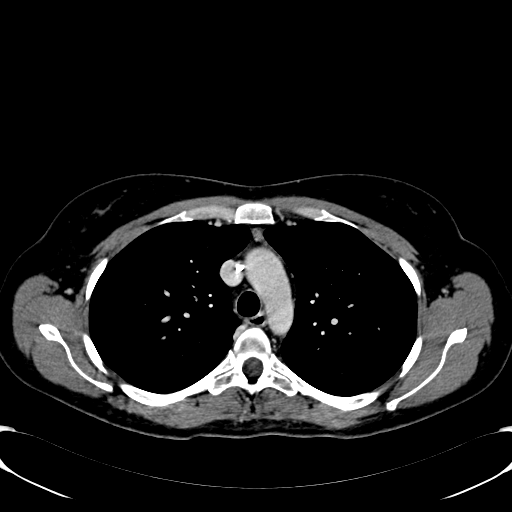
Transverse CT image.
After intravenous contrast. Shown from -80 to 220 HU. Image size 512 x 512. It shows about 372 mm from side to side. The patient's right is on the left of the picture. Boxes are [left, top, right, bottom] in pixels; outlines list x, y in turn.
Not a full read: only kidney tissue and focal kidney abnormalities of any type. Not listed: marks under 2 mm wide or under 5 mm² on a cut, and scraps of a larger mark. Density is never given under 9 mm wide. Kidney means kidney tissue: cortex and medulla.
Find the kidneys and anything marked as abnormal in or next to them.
The slice lies above the level of the kidneys, by about 15 cm; no kidney tissue is cut.